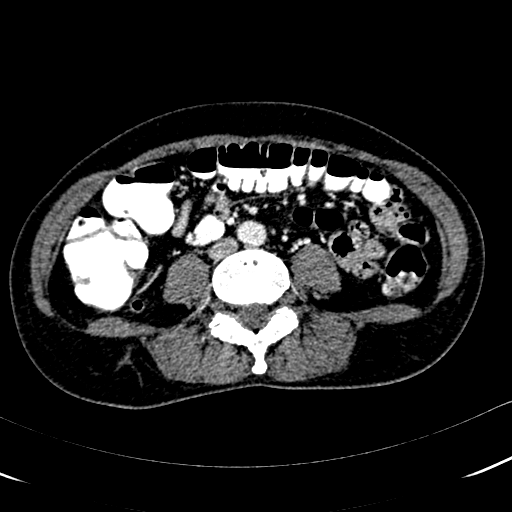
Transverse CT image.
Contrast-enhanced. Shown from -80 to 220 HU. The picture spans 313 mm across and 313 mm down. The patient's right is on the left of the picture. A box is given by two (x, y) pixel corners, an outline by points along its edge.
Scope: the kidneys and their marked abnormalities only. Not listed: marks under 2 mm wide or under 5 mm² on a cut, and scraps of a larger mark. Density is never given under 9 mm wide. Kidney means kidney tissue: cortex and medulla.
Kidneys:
No kidney is on this slice, which lies roughly 3 cm below the level of the kidneys.